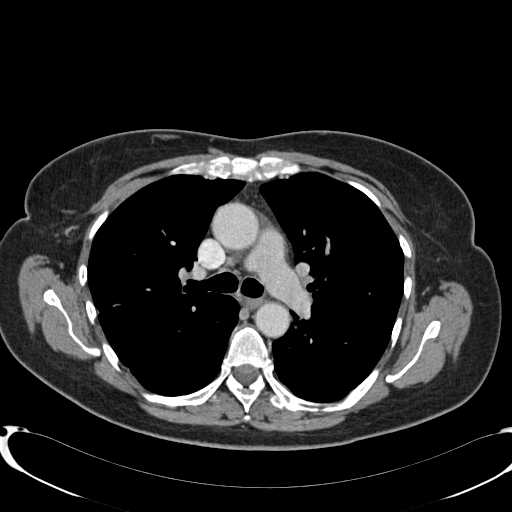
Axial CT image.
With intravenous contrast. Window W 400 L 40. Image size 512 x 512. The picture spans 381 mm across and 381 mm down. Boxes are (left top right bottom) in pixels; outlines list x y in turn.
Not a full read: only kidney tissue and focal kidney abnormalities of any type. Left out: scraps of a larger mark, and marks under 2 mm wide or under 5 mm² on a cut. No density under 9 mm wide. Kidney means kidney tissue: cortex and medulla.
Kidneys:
This slice is roughly 16 cm above the level of the kidneys and shows no kidney.